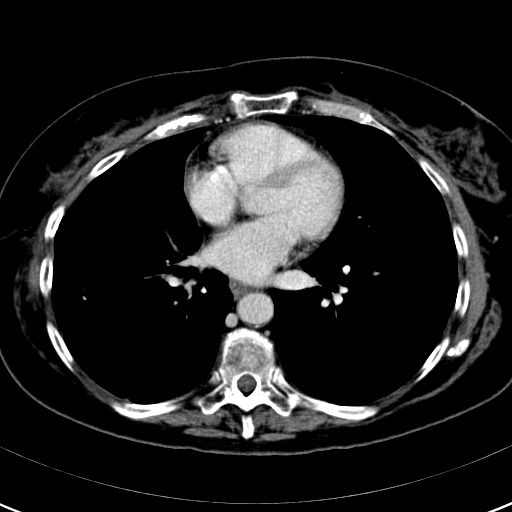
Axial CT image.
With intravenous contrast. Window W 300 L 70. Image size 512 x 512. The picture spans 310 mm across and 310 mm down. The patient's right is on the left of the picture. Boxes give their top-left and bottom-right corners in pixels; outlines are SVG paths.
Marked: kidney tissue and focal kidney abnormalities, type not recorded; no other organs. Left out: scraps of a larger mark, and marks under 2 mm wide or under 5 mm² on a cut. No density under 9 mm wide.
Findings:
The slice lies above the level of the kidneys, by roughly 9 cm; no kidney tissue is cut.